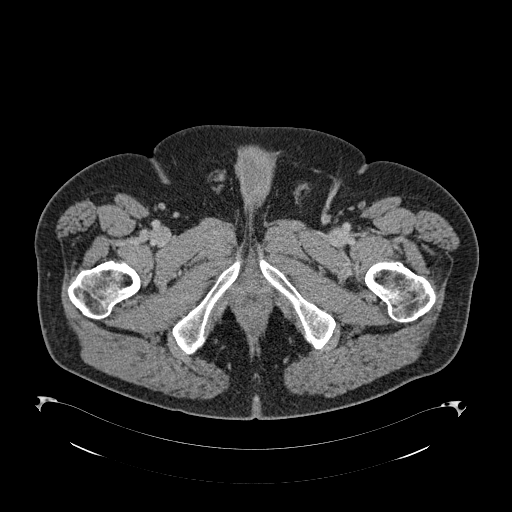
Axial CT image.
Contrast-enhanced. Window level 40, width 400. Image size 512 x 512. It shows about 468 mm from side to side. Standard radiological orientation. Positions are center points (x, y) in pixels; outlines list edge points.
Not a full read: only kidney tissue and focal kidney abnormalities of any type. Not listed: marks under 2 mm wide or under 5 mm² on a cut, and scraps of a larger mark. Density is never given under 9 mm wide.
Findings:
This slice is about 26 cm below the level of the kidneys and shows no kidney.